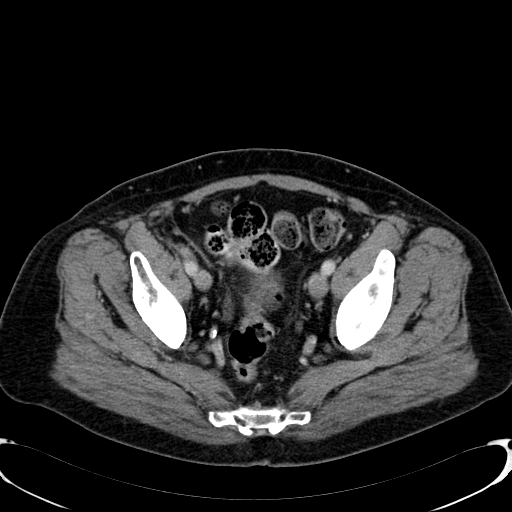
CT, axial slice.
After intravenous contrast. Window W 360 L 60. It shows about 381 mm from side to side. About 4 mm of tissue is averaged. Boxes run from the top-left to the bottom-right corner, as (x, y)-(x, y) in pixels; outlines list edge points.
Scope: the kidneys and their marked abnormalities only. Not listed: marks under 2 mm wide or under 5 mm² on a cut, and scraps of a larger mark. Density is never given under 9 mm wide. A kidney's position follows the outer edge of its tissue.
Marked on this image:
No kidney is on this slice, which lies about 13 cm below the level of the kidneys.